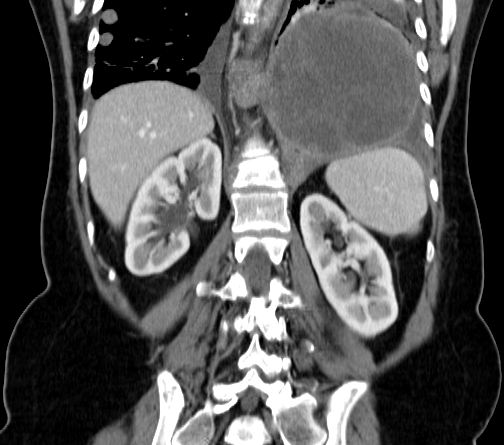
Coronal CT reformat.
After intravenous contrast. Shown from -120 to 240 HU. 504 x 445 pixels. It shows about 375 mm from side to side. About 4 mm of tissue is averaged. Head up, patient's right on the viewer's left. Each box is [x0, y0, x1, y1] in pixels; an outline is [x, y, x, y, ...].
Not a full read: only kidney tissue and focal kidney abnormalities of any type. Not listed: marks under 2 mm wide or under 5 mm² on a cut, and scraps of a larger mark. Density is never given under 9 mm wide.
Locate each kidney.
Right kidney tissue: outline [203, 139, 208, 139, 219, 146, 222, 160, 222, 185, 220, 208, 217, 215, 212, 220, 205, 220, 195, 215, 195, 202, 202, 187, 198, 166, 197, 165, 194, 169, 188, 169, 185, 173, 180, 174, 172, 185, 172, 203, 164, 203, 167, 202, 168, 201, 162, 200, 154, 212, 156, 214, 156, 218, 151, 224, 151, 238, 148, 241, 153, 245, 166, 245, 169, 242, 171, 236, 185, 232, 189, 237, 190, 246, 177, 261, 160, 274, 151, 274, 144, 276, 135, 276, 131, 274, 127, 268, 124, 259, 127, 247, 126, 234, 130, 222, 132, 206, 136, 199, 139, 189, 144, 180, 153, 172, 159, 164, 178, 155, 190, 145]. Left kidney tissue: outline [312, 194, 320, 194, 331, 200, 344, 212, 350, 221, 358, 223, 371, 234, 383, 250, 388, 260, 392, 272, 394, 293, 398, 303, 398, 316, 392, 325, 373, 337, 360, 335, 340, 318, 338, 313, 328, 300, 319, 283, 317, 274, 307, 250, 300, 224, 300, 208, 302, 201].
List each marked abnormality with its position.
No lesion is recorded in either kidney on this cut.